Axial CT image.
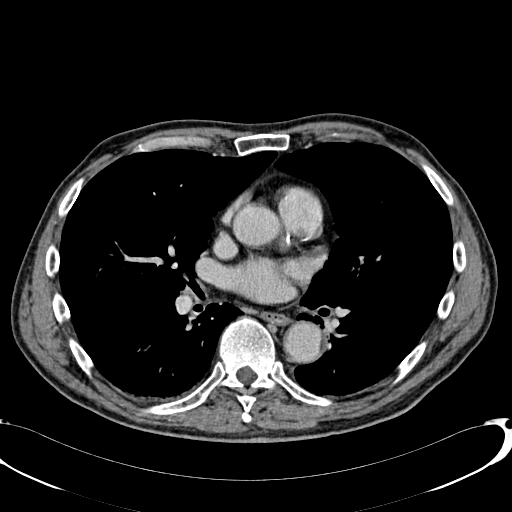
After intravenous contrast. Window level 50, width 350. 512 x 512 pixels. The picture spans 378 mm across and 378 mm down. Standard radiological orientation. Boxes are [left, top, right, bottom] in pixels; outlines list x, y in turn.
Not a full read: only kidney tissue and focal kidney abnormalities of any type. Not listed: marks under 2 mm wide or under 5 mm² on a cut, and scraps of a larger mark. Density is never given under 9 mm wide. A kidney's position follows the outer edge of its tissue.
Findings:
No kidney is on this slice, which lies roughly 14 cm above the level of the kidneys.